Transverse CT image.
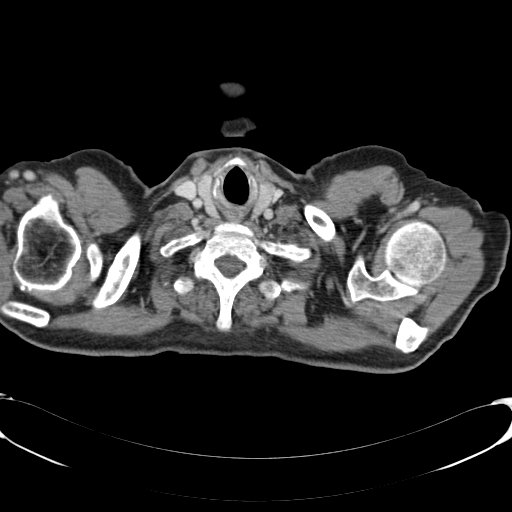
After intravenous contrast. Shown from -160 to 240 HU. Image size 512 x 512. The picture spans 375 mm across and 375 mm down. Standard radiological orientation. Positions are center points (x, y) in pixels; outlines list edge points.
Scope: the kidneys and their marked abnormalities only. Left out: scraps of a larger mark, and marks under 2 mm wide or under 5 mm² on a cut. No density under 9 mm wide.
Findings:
No kidney is on this slice, which lies roughly 28 cm above the level of the kidneys.